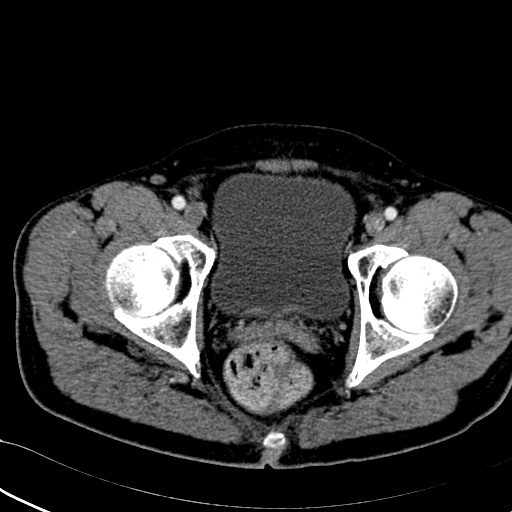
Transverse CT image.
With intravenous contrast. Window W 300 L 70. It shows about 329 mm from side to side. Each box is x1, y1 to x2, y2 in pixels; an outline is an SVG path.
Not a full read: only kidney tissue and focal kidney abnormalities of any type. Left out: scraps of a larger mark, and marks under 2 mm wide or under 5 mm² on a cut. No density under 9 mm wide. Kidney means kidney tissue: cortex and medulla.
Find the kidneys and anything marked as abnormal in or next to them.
No kidney is on this slice, which lies roughly 17 cm below the level of the kidney.